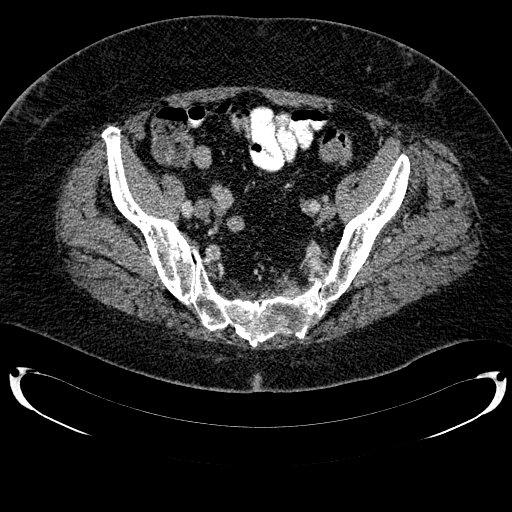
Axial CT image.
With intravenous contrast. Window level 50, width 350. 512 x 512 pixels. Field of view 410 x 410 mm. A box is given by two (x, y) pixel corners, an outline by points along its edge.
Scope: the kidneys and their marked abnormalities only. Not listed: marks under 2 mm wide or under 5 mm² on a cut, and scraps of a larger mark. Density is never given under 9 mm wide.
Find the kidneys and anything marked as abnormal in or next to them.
The slice lies below the level of the kidney, by about 9 cm; no kidney tissue is cut.